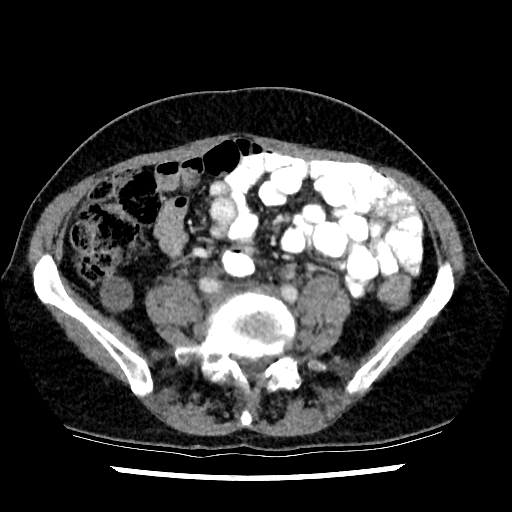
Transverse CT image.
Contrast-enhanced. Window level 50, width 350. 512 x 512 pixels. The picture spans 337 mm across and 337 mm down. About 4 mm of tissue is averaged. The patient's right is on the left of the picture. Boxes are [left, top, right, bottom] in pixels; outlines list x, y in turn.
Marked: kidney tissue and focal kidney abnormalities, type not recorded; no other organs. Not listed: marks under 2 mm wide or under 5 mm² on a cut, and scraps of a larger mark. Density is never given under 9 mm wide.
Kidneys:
This slice is roughly 4 cm below the level of the kidneys and shows no kidney.